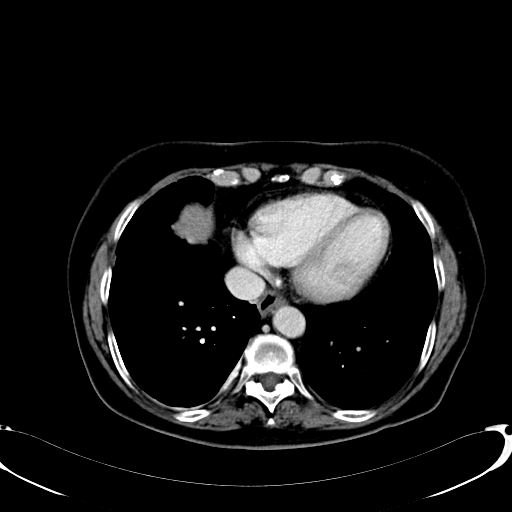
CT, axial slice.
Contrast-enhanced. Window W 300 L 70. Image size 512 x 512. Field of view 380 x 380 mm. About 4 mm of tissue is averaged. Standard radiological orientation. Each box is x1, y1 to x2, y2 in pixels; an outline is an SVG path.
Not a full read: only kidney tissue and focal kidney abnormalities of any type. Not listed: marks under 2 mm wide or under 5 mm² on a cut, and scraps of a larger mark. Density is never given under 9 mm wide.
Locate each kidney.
No kidney is on this slice, which lies about 7 cm above the level of the kidneys.
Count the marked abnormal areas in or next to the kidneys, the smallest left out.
None.